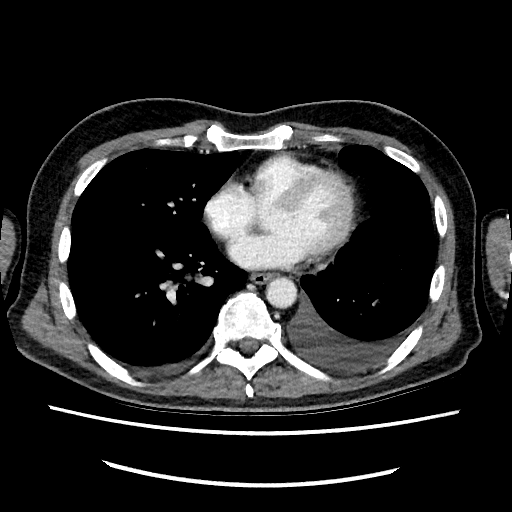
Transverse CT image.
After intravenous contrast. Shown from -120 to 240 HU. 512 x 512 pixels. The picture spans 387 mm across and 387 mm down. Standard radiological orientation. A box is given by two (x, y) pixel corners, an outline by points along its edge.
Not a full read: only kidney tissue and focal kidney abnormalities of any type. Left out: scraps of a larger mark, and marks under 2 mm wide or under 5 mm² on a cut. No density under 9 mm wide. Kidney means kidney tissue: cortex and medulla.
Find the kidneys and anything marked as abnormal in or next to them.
No kidney is on this slice, which lies about 11 cm above the level of the kidney.